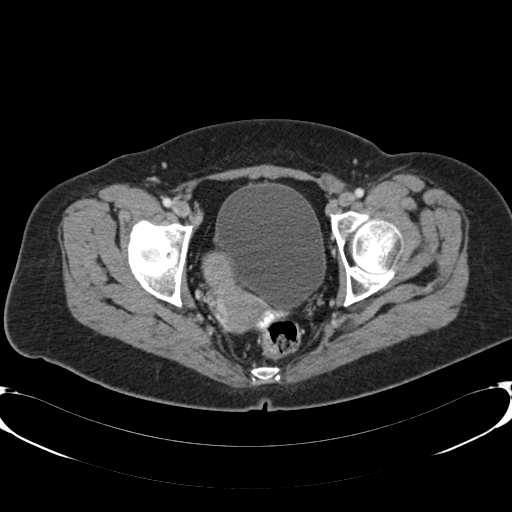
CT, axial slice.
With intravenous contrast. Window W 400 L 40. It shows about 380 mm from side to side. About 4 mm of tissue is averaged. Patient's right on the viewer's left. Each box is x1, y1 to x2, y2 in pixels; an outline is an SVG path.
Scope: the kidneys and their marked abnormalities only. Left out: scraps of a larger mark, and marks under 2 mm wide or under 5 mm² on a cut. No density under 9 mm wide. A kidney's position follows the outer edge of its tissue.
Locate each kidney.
No kidney is on this slice, which lies roughly 14 cm below the level of the kidney.
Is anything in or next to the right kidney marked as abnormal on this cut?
No.
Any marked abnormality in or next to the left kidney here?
No.